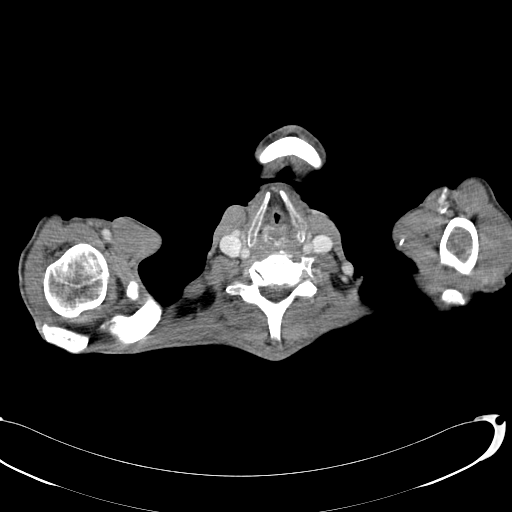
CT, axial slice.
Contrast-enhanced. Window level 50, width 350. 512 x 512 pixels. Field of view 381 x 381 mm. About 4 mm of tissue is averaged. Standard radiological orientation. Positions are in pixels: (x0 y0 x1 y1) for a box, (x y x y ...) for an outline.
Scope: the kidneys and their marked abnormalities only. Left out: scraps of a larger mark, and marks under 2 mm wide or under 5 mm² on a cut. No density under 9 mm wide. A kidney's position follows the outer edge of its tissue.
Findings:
The slice lies above the level of the kidney, by about 35 cm; no kidney tissue is cut.